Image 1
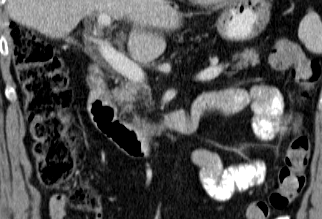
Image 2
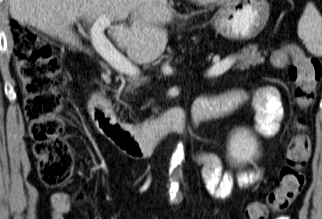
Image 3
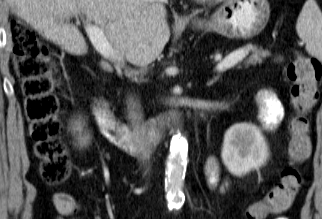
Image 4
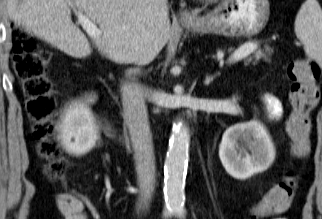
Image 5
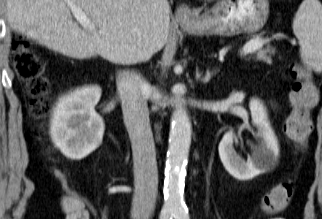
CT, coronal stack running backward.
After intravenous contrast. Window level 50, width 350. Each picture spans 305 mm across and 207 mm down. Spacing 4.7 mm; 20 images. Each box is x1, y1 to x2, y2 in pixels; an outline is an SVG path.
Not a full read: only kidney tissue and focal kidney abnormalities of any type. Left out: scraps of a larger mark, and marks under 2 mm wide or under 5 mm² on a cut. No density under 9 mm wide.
The left kidney comes into view on image 2. The right kidney comes into view on image 3. Image 2: left kidney x1=227 y1=128 x2=259 y2=165. 0.9 x 0.7 cm focal abnormality of the right kidney, medial lower pole, seen on image 4, x1=94 y1=137 x2=104 y2=148. 0.6 x 0.5 cm focal abnormality of the right kidney, anterior lower pole, on image 4 at x1=69 y1=137 x2=75 y2=143. The left kidney shows a focal abnormality that goes on past image 5.
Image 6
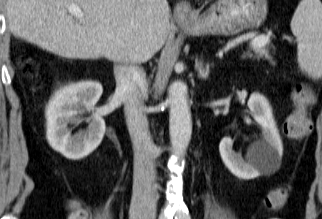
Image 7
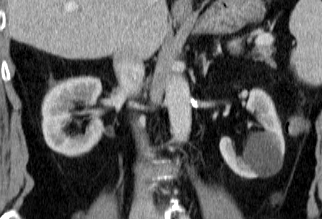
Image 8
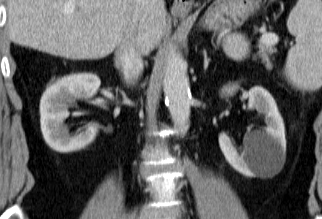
On image 7, right kidney x1=40 y1=74 x2=106 y2=159. A focal abnormality on the left continues beyond image 8.
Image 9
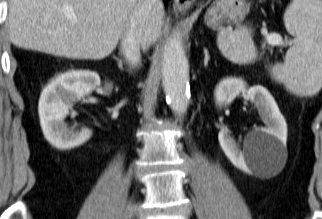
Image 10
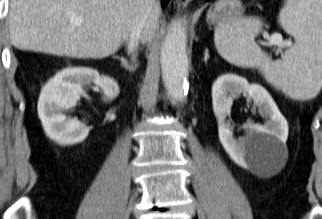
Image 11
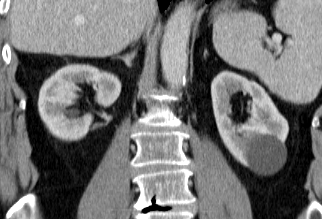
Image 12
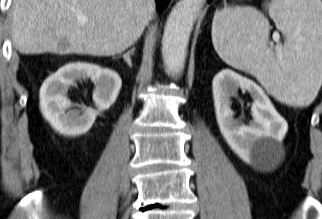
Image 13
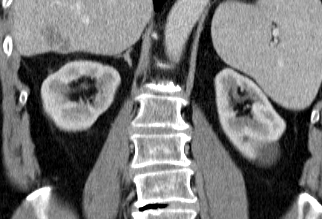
On image 12, right kidney x1=38 y1=59 x2=123 y2=138 and left kidney outline M223 69H232L242 76L252 79L270 99L276 110L288 123V130L283 142L280 143L272 138L266 137L260 138L255 142L250 150V164L234 152L224 139L218 125L215 111L213 80L216 74Z. Focal abnormality of the left kidney, posterolateral lower pole, 4.9 x 4.2 cm, seen from image 5 to 13; on image 9 it is at outline M254 130H262L272 135H275L283 142L287 148V160L283 169L276 176L270 179H258L253 176L243 160L244 138L248 132Z; attenuation near 5 HU, near water density, darker than the nearby kidney tissue (about 100 HU). The left kidney has a focal abnormality of 0.7 x 0.6 cm, posterior interpolar region, on image 13 at x1=241 y1=134 x2=250 y2=142.
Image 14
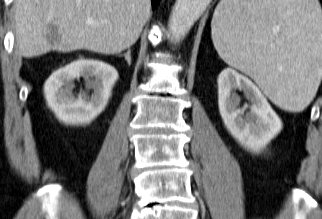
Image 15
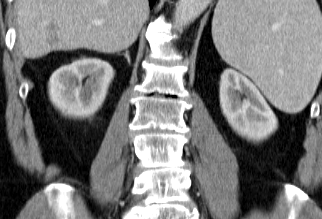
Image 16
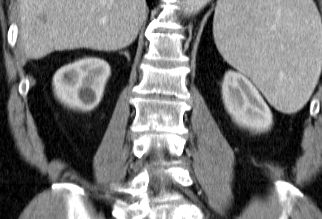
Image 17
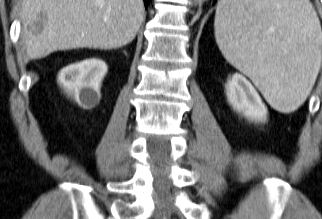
Image 15: right kidney x1=48 y1=54 x2=115 y2=120 and left kidney x1=217 y1=66 x2=279 y2=143. Focal abnormality of the right kidney, posterolateral upper pole, 0.9 x 0.8 cm, on images 16 to 17, widest on image 16 at x1=62 y1=71 x2=73 y2=82. A further focal abnormality on the right goes on past image 17.
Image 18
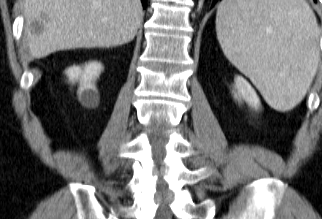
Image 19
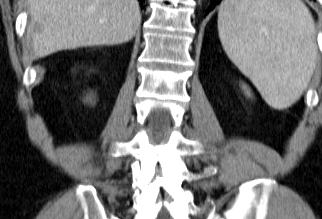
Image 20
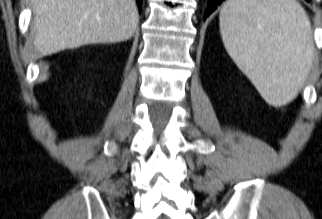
2.4 x 2.0 cm focal abnormality of the right kidney, posterior part, at the junction of the interpolar region and upper pole, seen from image 14 to 19; on image 17 it is at x1=77 y1=85 x2=101 y2=109; attenuation near 15 HU, darker than the nearby kidney tissue (about 120 HU). The left kidney ends on image 18. Right kidney: last seen on image 18.
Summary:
Right kidney: about 11.5 cm long, about 170 mL of kidney tissue, four marked focal abnormalities.
The left kidney measures about 12 cm from pole to pole (tissue volume about 160 mL), with two marked focal abnormalities.